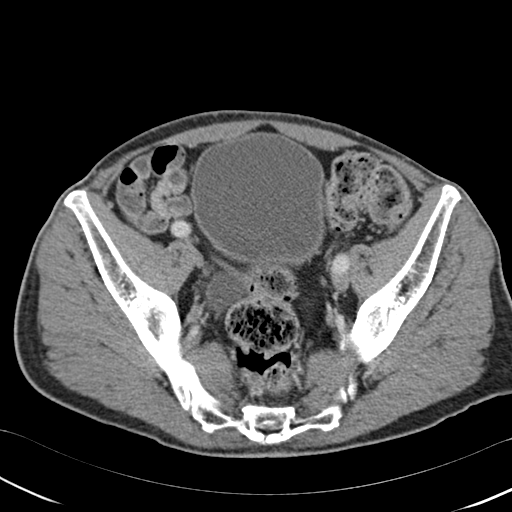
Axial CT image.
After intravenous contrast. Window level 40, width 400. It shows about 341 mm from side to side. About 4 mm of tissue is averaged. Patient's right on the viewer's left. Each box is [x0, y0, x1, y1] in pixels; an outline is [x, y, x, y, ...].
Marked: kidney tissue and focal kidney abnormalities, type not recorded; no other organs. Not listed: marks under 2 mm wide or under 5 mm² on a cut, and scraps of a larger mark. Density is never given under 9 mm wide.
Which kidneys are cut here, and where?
The slice lies below the level of the kidneys, by roughly 12 cm; no kidney tissue is cut.
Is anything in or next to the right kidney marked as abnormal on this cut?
No.
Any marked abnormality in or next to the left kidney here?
No.